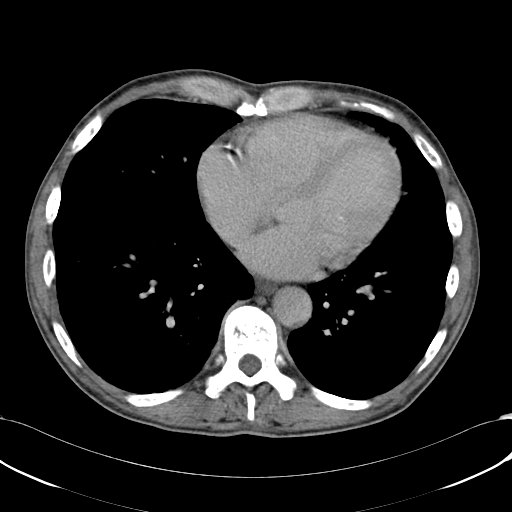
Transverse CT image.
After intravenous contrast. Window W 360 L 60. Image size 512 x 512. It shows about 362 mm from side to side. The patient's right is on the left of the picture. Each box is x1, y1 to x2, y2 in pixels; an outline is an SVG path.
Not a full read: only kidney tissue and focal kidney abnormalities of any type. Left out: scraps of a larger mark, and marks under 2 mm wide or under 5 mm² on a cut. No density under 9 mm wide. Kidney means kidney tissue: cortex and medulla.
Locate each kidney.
The slice lies above the level of the kidneys, by about 8 cm; no kidney tissue is cut.
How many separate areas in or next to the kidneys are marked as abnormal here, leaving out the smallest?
None.